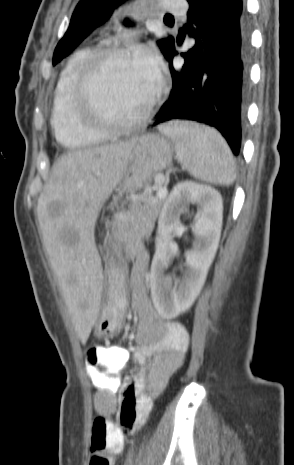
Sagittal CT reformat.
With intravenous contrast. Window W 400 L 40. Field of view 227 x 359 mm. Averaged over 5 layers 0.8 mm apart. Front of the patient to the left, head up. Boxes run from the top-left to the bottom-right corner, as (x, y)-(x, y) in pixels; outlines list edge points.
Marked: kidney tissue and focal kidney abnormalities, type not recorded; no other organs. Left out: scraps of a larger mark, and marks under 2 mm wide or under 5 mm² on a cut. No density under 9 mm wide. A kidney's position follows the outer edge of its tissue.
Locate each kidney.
Left kidney tissue: (147, 179)-(225, 321).
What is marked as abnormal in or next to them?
None to list on this cut.